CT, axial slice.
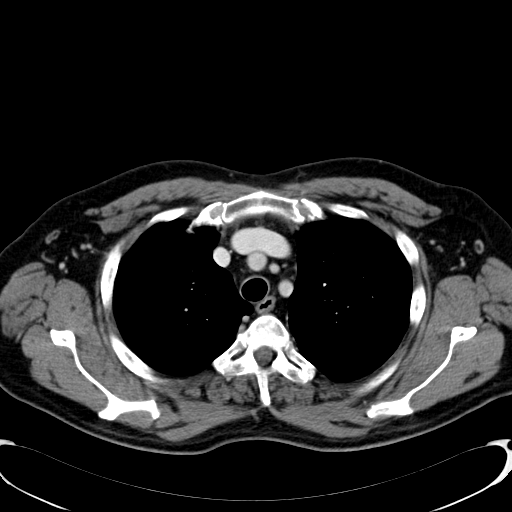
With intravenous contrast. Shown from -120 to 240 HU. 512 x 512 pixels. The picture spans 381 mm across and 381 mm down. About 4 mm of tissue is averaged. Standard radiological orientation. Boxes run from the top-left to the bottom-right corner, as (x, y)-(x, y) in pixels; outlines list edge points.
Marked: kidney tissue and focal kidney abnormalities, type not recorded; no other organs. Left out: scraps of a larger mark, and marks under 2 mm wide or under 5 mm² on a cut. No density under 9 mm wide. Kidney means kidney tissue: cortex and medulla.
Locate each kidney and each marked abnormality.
No kidney is on this slice, which lies roughly 24 cm above the level of the kidneys.